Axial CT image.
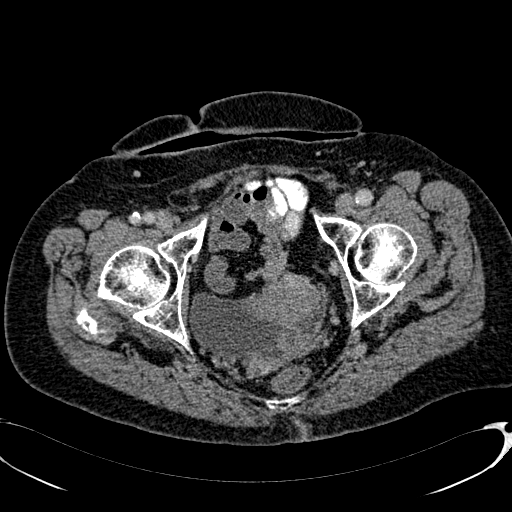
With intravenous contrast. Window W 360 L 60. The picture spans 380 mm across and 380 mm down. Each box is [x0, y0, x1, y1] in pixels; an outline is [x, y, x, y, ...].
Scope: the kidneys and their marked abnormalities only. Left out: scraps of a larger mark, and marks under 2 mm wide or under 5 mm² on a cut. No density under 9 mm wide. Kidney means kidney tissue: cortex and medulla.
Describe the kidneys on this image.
No kidney is on this slice, which lies about 12 cm below the level of the kidneys.